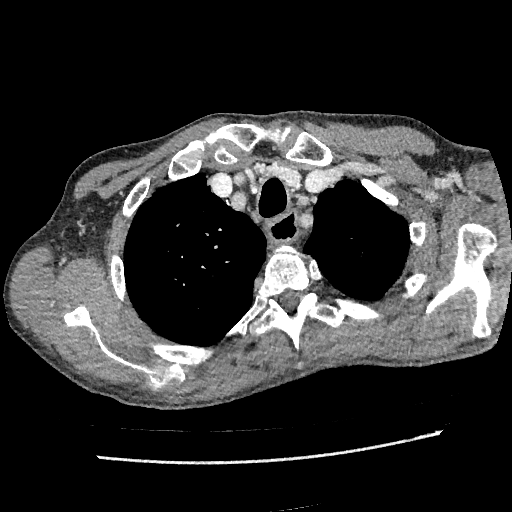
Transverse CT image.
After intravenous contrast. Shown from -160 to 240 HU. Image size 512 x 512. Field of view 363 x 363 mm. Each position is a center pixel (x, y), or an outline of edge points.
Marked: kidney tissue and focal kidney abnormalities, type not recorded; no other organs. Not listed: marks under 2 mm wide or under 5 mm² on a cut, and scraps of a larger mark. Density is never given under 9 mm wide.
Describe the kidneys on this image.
No kidney is on this slice, which lies roughly 19 cm above the level of the kidneys.